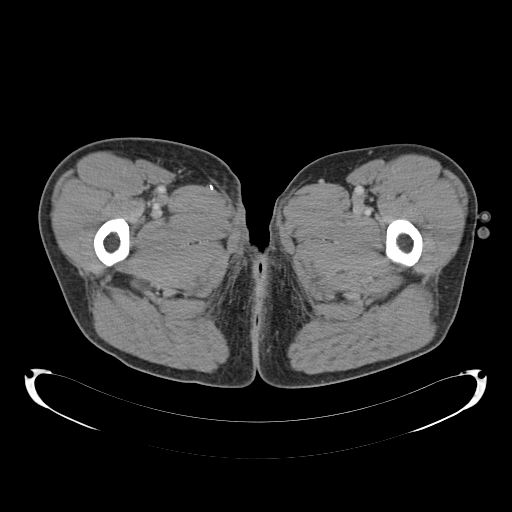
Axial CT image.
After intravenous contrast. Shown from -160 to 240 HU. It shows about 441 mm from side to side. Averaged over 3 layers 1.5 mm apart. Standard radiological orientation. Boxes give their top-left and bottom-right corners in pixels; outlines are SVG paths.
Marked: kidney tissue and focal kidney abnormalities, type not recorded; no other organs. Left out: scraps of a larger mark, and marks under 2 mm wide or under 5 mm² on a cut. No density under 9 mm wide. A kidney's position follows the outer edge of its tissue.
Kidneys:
No kidney is on this slice, which lies about 23 cm below the level of the kidneys.